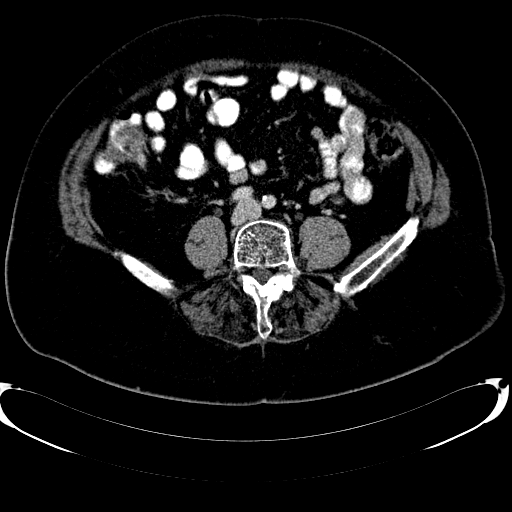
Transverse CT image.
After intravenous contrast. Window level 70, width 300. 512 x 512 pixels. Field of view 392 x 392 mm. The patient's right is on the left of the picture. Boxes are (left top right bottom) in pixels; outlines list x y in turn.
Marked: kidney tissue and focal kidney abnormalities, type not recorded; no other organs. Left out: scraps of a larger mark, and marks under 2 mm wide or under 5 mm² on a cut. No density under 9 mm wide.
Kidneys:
The slice lies below the level of the kidneys, by roughly 3 cm; no kidney tissue is cut.